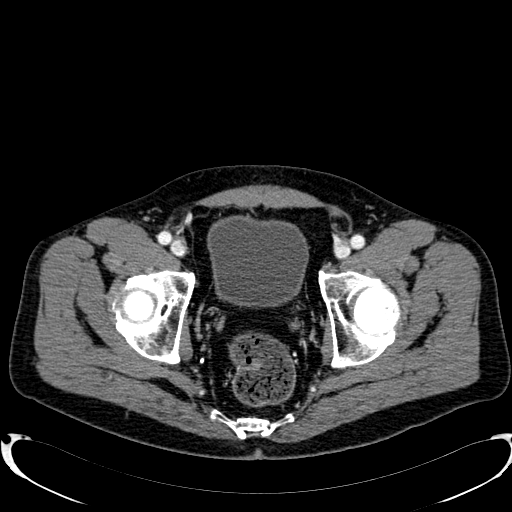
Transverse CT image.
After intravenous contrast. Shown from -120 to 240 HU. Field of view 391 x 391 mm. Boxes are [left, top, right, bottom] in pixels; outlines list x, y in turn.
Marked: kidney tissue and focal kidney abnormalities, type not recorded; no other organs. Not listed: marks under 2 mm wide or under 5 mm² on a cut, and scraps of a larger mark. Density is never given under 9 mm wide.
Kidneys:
No kidney is on this slice, which lies roughly 14 cm below the level of the kidney.